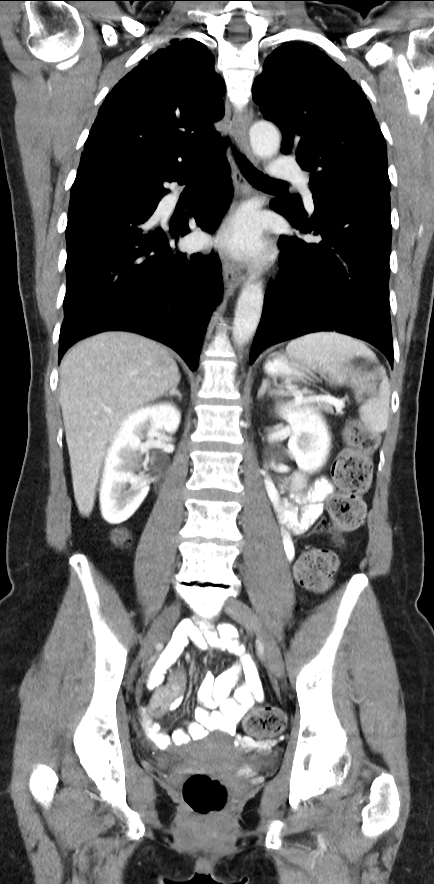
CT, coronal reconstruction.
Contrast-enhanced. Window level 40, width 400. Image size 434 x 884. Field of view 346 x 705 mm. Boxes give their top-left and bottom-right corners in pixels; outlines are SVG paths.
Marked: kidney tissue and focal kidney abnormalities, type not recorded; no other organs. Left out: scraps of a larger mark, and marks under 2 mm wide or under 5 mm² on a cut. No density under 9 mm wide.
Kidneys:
Right kidney tissue: x1=98 y1=401 x2=182 y2=526. The left renal parenchyma is at x1=277 y1=402 x2=333 y2=491.
No abnormality is recorded in either kidney on this cut.